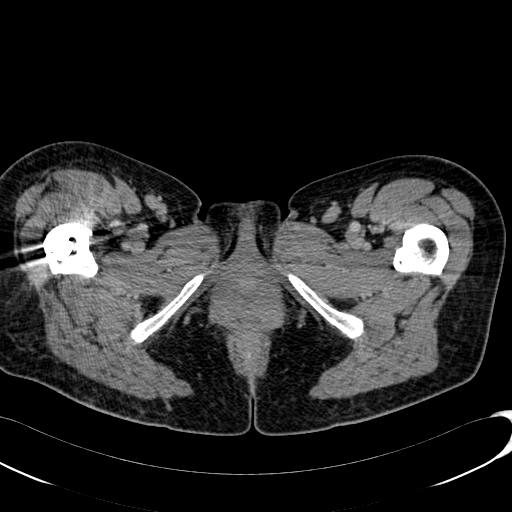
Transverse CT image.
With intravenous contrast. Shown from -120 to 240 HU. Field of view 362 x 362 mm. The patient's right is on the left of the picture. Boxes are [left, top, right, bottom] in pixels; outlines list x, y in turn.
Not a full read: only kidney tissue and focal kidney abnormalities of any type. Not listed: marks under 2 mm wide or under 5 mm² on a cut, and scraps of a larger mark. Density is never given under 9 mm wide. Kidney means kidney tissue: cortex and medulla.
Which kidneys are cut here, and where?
This slice is roughly 25 cm below the level of the kidneys and shows no kidney.
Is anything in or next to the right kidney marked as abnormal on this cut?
No.
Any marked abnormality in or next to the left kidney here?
No.